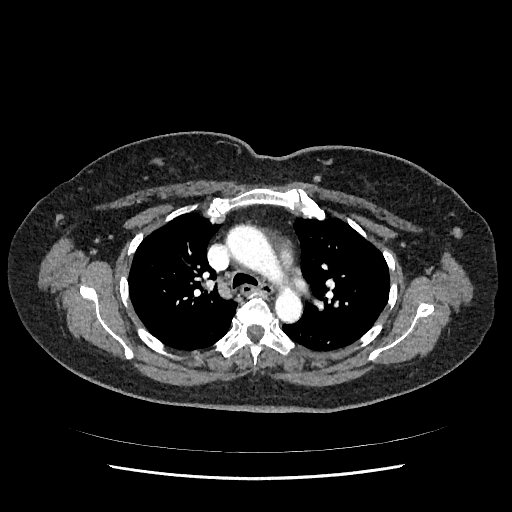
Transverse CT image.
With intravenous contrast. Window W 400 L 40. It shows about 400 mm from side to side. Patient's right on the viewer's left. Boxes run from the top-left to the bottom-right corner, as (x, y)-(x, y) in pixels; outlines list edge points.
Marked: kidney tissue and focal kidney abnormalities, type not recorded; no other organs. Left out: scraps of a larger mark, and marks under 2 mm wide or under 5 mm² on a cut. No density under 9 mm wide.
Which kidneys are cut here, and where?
The slice lies above the level of the kidneys, by about 15 cm; no kidney tissue is cut.
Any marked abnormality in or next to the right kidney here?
No.
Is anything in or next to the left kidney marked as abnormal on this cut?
No.